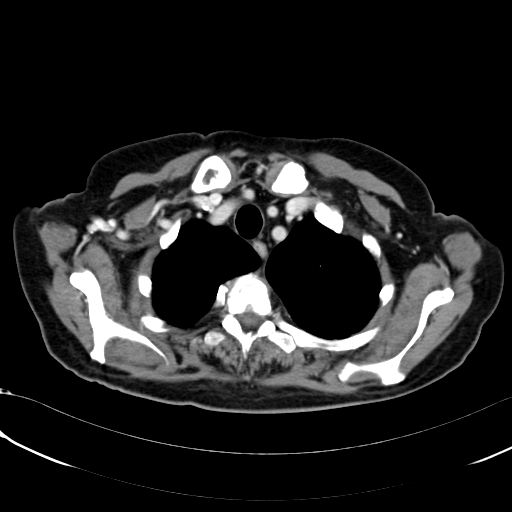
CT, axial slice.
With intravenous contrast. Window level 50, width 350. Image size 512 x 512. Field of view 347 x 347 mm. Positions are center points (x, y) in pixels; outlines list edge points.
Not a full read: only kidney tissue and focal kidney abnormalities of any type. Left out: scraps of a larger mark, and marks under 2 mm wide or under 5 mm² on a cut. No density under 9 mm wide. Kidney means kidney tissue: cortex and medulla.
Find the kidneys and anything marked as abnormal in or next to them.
No kidney is on this slice, which lies roughly 20 cm above the level of the kidneys.